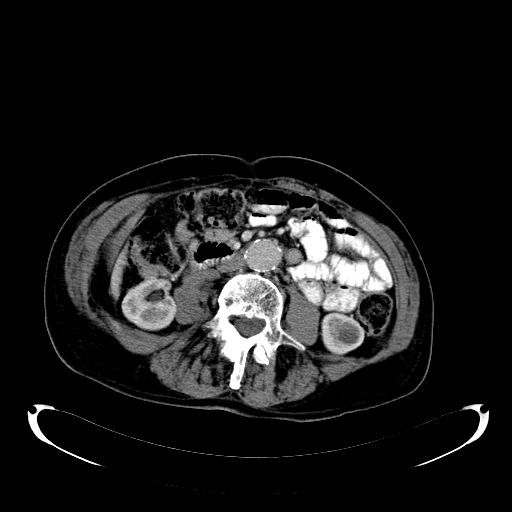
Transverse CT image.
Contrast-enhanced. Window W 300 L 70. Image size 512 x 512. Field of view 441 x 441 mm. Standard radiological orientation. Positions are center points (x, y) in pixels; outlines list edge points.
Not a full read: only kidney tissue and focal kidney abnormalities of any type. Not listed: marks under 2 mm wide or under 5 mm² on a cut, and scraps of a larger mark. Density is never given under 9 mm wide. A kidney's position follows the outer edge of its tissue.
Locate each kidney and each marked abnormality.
Right kidney tissue: outline (151, 277) (157, 277) (160, 280) (165, 280) (167, 282) (165, 286) (166, 287) (171, 286) (170, 291) (168, 292) (168, 294) (172, 296) (176, 308) (175, 316) (171, 324) (165, 327) (164, 329) (158, 331) (140, 329) (135, 324) (131, 323) (124, 316) (122, 311) (122, 302) (129, 292) (129, 290) (137, 286) (138, 284) (146, 280) (149, 280). Left kidney tissue: outline (329, 313) (345, 314) (355, 319) (359, 323) (365, 331) (365, 339) (361, 346) (346, 354) (332, 353) (325, 347) (322, 338) (322, 322) (323, 318), at the level of its lower third.
[{"finding": "abnormality", "kidney": "right", "notes": "under 5 mm on this cut", "location": "center (167, 285)"},
{"finding": "abnormality", "kidney": "left", "notes": "seen only at its margin on this cut", "location": "center (349, 336)"}]